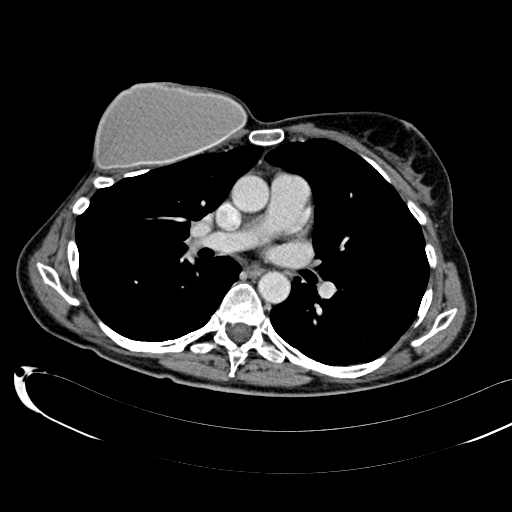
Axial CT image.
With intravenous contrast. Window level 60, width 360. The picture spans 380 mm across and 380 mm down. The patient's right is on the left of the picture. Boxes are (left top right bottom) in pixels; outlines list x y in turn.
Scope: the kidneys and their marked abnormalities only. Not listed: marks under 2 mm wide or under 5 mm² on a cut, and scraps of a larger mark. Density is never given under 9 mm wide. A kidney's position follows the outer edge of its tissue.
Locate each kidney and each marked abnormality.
This slice is about 12 cm above the level of the kidneys and shows no kidney.